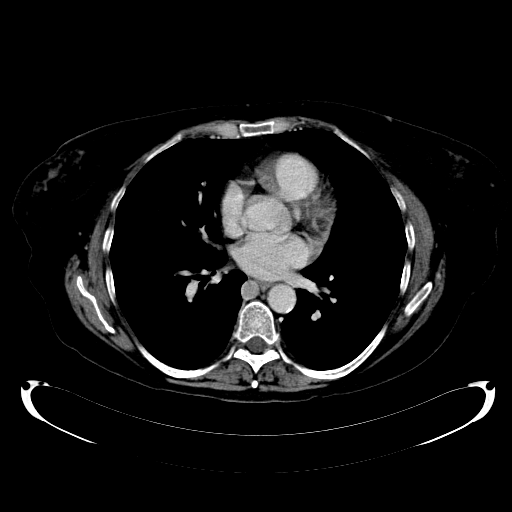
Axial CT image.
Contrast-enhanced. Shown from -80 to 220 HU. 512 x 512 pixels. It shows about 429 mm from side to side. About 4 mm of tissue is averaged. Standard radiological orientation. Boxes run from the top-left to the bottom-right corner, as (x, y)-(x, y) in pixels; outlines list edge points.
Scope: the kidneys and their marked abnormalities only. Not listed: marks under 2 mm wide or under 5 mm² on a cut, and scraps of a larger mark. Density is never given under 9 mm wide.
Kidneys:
This slice is roughly 11 cm above the level of the kidney and shows no kidney.